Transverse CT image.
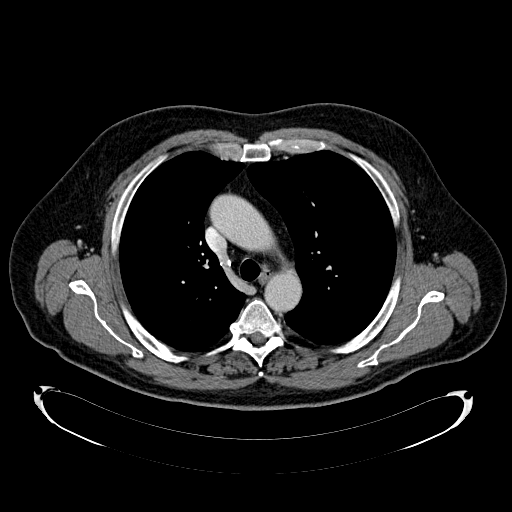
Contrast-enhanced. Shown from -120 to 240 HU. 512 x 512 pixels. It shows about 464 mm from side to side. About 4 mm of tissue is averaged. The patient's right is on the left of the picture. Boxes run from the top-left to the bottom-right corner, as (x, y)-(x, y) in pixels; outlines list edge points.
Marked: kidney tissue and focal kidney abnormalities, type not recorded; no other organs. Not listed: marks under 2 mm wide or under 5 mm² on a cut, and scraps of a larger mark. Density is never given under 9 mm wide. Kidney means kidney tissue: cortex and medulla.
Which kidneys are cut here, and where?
No kidney is on this slice, which lies about 20 cm above the level of the kidneys.
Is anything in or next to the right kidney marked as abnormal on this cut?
No.
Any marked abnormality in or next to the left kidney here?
No.